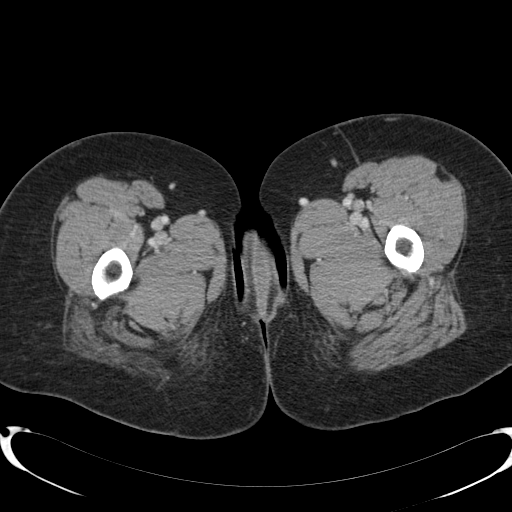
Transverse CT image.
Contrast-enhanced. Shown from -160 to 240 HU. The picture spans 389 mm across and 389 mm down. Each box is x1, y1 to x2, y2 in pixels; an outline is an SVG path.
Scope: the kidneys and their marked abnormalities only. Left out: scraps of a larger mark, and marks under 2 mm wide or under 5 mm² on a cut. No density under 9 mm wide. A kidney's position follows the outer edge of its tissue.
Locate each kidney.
This slice is roughly 26 cm below the level of the kidneys and shows no kidney.
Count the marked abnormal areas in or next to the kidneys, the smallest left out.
None.